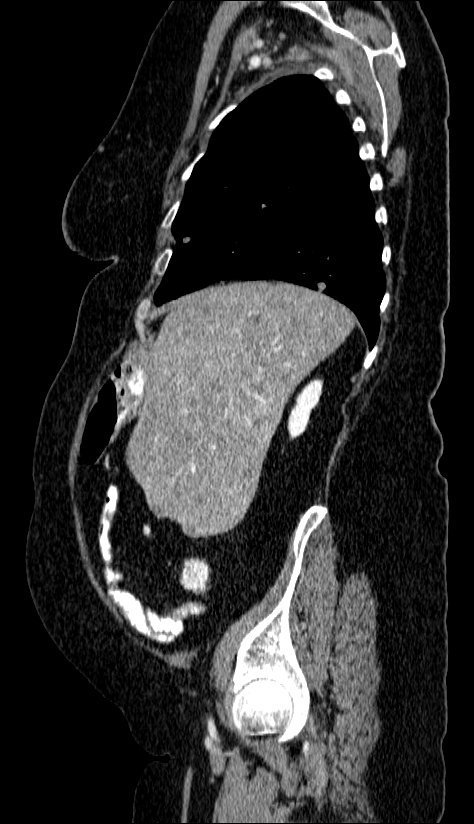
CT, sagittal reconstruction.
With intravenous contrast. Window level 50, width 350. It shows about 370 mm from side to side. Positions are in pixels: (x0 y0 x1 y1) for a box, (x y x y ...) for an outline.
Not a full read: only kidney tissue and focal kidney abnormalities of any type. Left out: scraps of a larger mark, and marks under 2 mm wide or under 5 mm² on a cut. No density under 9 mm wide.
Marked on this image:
Right kidney tissue: (287 380 323 440).
No focal lesion is recorded in the right kidney on this cut.